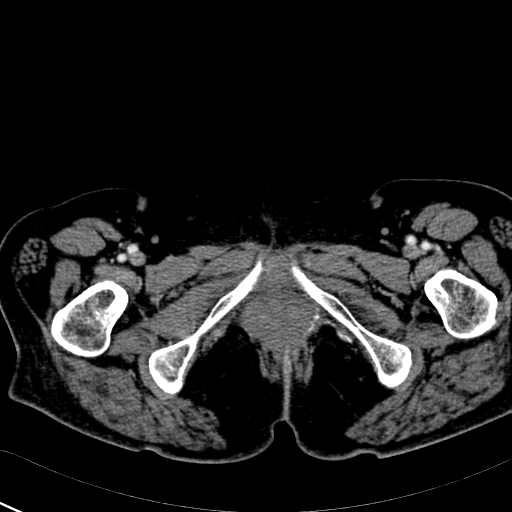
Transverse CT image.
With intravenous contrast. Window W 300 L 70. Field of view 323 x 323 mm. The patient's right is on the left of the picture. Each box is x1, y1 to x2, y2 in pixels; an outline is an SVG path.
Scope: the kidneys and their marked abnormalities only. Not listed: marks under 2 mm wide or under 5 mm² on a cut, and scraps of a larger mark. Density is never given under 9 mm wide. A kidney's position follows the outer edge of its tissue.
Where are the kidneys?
This slice is roughly 20 cm below the level of the kidneys and shows no kidney.
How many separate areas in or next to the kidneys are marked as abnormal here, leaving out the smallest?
None.